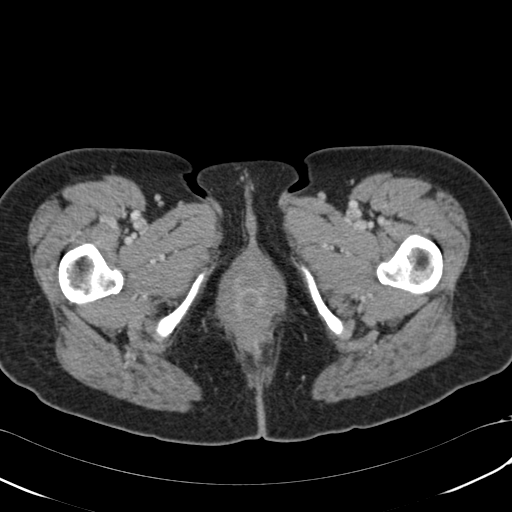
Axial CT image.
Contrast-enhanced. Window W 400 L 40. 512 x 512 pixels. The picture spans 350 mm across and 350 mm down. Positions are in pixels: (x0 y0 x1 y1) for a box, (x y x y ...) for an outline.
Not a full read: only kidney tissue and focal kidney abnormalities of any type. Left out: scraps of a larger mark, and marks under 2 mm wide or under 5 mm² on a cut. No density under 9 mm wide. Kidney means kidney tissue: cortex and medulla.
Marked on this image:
No kidney is on this slice, which lies roughly 21 cm below the level of the kidneys.